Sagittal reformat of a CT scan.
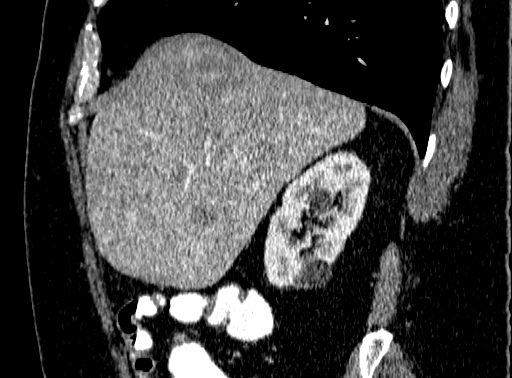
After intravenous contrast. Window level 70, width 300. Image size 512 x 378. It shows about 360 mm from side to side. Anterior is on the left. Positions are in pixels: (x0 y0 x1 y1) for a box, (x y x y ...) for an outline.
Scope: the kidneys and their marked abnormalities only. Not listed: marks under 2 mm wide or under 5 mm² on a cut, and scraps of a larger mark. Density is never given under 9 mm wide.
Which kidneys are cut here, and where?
Right kidney tissue: outline (338 151 347 151 349 153 353 153 367 166 370 171 370 185 368 188 366 205 360 217 360 222 350 237 347 239 333 268 326 261 315 258 312 255 316 248 317 239 319 237 316 234 316 230 318 228 324 228 327 222 332 218 331 217 333 212 338 211 340 209 341 196 338 194 332 196 324 190 321 190 314 194 310 200 309 207 303 211 300 217 300 227 294 230 292 237 290 239 292 243 295 245 297 243 300 243 304 237 311 237 311 245 303 248 300 252 300 254 304 256 303 265 300 274 296 277 294 281 295 284 299 289 283 290 281 288 276 288 269 282 265 263 266 240 267 235 269 233 270 222 272 220 272 217 277 209 282 205 285 191 292 181 326 156 332 155).
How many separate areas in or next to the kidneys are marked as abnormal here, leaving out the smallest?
One.
29 x 25 mm lesion of the right kidney, lower pole, at (293 253 333 289); about 15 HU inside, lower than the kidney tissue beside it (about 135 HU).